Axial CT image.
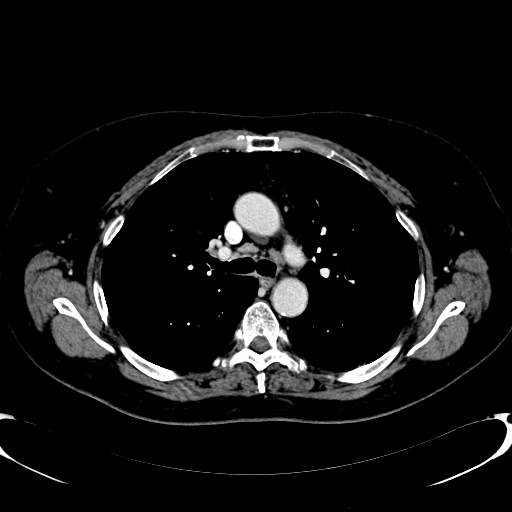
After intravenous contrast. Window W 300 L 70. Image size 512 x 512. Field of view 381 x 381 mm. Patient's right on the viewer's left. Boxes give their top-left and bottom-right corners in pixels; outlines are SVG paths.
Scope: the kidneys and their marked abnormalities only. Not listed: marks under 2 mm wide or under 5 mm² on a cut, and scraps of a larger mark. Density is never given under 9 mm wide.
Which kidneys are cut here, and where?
No kidney is on this slice, which lies about 17 cm above the level of the kidney.
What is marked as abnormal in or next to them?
None.